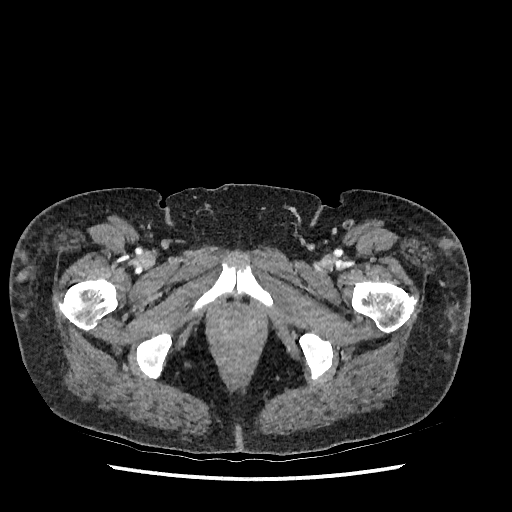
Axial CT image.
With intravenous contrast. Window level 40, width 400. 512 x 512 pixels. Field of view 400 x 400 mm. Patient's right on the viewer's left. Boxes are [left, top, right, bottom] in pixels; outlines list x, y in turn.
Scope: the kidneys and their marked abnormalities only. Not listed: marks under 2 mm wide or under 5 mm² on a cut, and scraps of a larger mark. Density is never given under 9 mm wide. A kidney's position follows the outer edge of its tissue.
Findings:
No kidney is on this slice, which lies roughly 17 cm below the level of the kidneys.